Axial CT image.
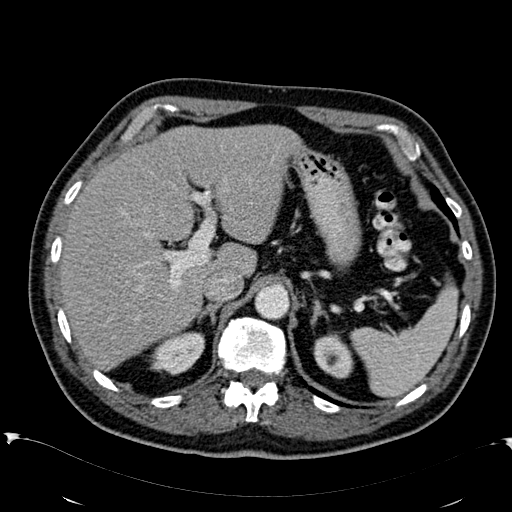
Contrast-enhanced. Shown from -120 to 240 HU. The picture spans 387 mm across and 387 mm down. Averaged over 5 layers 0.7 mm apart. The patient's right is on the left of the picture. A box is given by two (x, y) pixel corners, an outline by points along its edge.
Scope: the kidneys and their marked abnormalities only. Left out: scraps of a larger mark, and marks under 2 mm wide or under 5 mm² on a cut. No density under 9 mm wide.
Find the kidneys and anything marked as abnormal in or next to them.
Right kidney tissue: outline (187, 333) (196, 333) (200, 335) (204, 340) (204, 351) (201, 356) (192, 364) (191, 367) (186, 372) (179, 375) (172, 375) (164, 370) (153, 369) (152, 367) (154, 354) (157, 348) (162, 343), cut through its upper third. Left kidney tissue: outline (328, 335) (339, 336) (352, 353) (353, 369) (348, 377) (333, 377) (330, 374) (324, 372) (316, 363) (314, 353) (315, 341) (320, 337), at the level of its upper third.
| Finding | Site and notes | Size | Density | Location |
|---|---|---|---|---|
| focal lesion, left kidney | - | 11 x 10 mm | average density -10 HU, lower than the kidney tissue beside it (about 130 HU) | (325, 351)-(340, 368) |
The right kidney shows no marked focal lesion here.